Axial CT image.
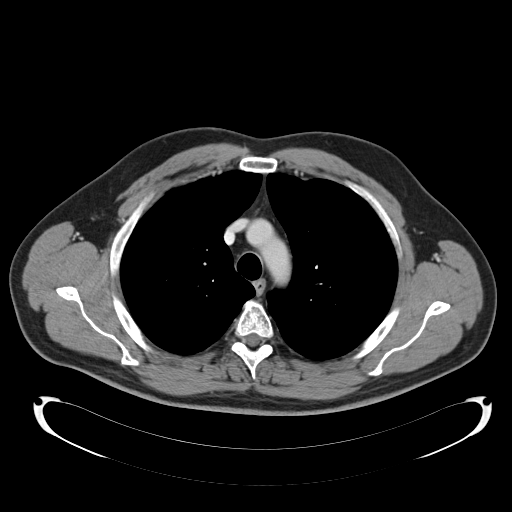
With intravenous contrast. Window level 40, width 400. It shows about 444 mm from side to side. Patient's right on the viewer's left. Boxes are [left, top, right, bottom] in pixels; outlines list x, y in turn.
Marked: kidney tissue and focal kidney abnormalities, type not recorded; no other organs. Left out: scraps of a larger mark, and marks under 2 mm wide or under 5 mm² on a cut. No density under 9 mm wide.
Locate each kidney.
The slice lies above the level of the kidneys, by roughly 22 cm; no kidney tissue is cut.
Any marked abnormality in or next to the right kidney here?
No.
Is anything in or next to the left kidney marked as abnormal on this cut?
No.